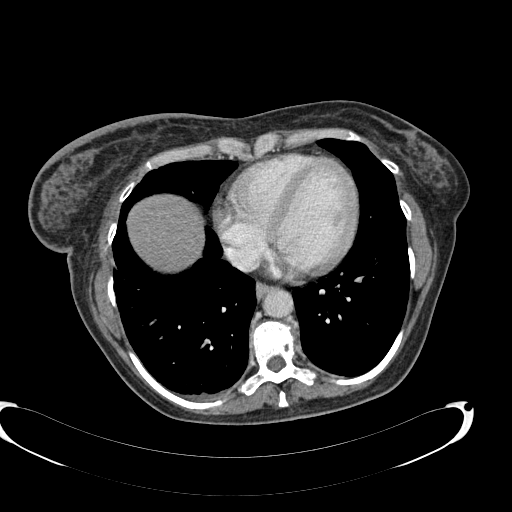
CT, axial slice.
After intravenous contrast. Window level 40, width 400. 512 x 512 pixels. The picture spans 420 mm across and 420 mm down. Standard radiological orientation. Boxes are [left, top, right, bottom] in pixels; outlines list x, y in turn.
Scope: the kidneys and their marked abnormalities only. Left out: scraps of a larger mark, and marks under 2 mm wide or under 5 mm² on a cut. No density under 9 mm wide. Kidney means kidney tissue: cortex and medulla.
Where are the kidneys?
The slice lies above the level of the kidneys, by roughly 7 cm; no kidney tissue is cut.
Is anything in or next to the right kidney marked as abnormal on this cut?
No.
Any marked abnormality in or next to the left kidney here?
No.